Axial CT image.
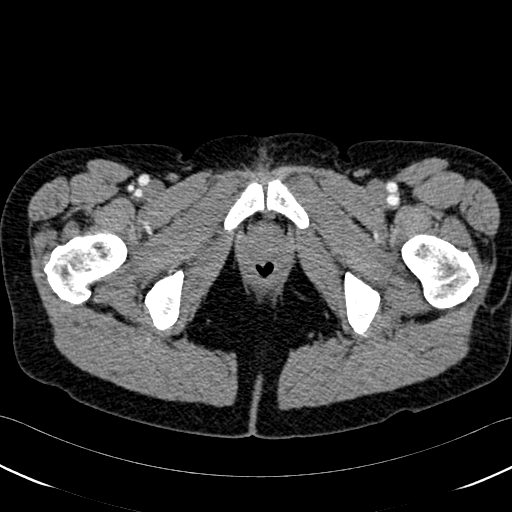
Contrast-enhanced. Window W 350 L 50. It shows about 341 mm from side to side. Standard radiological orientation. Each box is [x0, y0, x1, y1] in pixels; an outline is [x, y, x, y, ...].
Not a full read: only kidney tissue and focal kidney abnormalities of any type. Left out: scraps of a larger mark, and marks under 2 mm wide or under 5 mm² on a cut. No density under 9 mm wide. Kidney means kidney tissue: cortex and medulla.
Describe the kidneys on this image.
This slice is roughly 21 cm below the level of the kidneys and shows no kidney.